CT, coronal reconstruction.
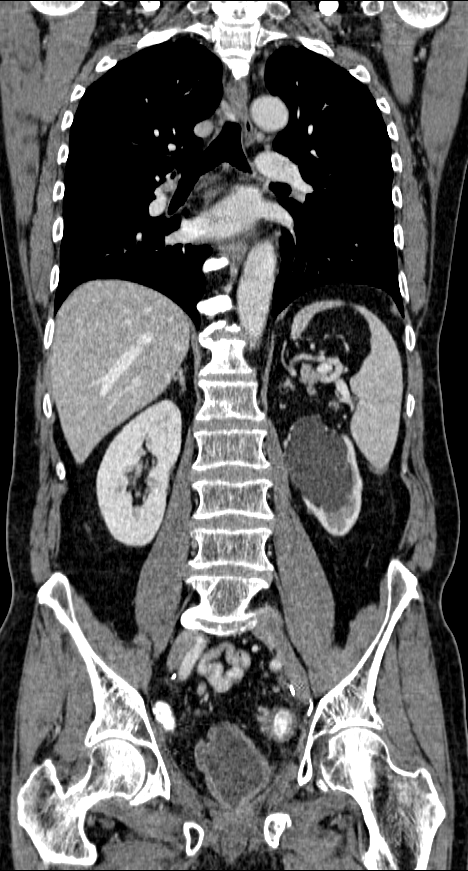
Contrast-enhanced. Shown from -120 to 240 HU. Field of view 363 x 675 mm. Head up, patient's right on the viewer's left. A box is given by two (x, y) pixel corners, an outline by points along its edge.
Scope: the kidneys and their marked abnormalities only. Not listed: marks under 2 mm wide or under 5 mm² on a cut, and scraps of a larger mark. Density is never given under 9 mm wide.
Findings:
Right kidney tissue: outline (164, 400) (172, 402) (178, 408) (181, 414) (181, 447) (178, 458) (169, 473) (168, 489) (166, 492) (166, 505) (162, 520) (154, 536) (147, 545) (132, 546) (119, 540) (112, 534) (108, 528) (104, 516) (99, 507) (97, 493) (97, 476) (100, 465) (115, 437) (136, 416) (142, 414) (145, 410) (154, 404) (158, 404). Left kidney tissue: outline (346, 439) (351, 441) (354, 453) (357, 458) (358, 469) (362, 484) (361, 509) (359, 516) (351, 530) (339, 538) (337, 536) (332, 536) (327, 532) (318, 519) (310, 511) (303, 498) (305, 497) (310, 499) (318, 507) (325, 509) (327, 513) (332, 513) (349, 500) (352, 490) (352, 485) (350, 476) (350, 465) (347, 458) (347, 446) (345, 440).
No abnormality is recorded in either kidney on this cut.